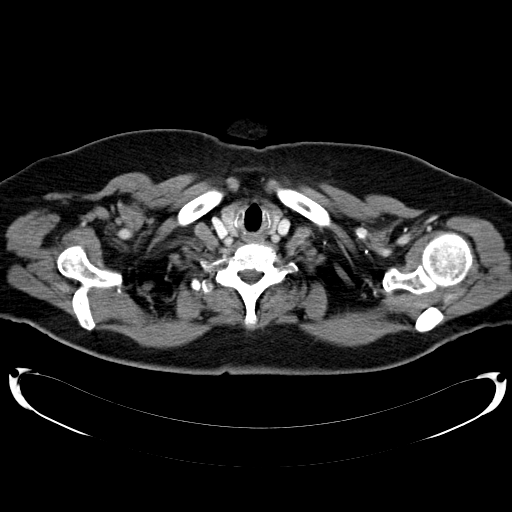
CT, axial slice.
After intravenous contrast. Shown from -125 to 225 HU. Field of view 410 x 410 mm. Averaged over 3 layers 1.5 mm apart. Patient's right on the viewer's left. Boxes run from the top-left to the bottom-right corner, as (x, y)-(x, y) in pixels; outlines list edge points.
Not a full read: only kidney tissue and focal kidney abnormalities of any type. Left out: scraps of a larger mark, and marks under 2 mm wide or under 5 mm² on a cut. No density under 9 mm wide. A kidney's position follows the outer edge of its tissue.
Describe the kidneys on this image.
No kidney is on this slice, which lies roughly 33 cm above the level of the kidney.